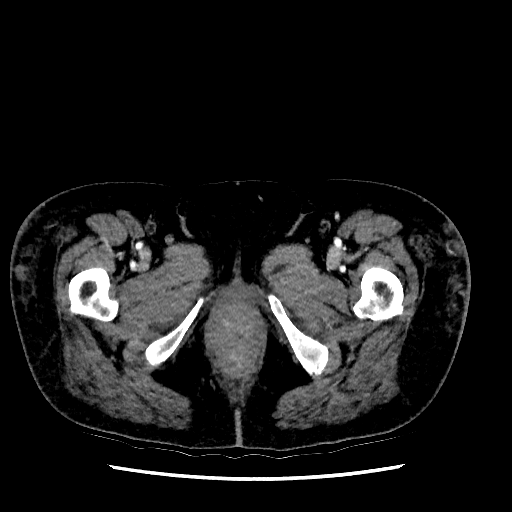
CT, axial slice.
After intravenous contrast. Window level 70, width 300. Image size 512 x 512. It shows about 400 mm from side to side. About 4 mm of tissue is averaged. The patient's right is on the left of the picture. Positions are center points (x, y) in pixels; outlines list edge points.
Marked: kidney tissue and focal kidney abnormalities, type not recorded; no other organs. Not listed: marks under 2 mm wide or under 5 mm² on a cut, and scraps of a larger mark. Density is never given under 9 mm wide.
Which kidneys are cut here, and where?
This slice is roughly 19 cm below the level of the kidneys and shows no kidney.
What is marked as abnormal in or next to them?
None.